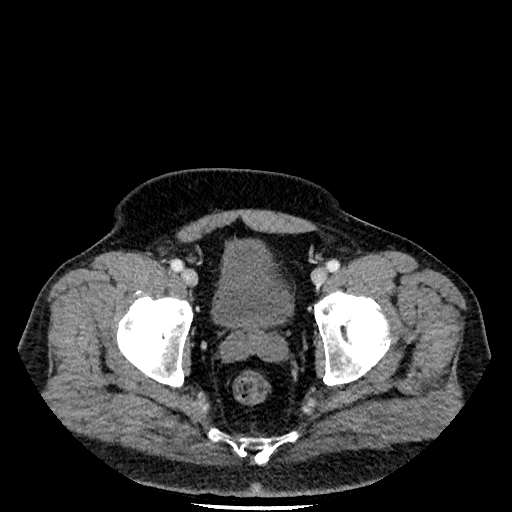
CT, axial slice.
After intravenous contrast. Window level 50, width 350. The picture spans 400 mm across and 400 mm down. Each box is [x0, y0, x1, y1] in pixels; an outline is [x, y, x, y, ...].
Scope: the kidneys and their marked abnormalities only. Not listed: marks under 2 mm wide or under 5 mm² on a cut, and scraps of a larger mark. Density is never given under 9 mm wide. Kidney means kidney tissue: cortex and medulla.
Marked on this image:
This slice is roughly 14 cm below the level of the kidney and shows no kidney.